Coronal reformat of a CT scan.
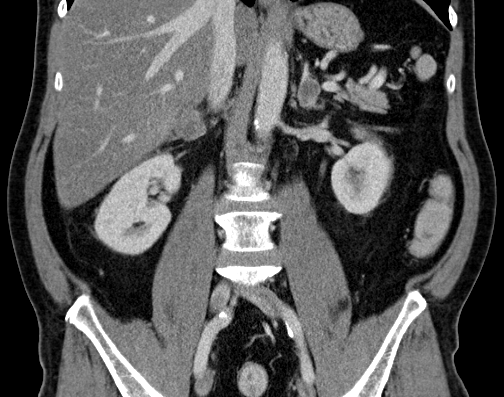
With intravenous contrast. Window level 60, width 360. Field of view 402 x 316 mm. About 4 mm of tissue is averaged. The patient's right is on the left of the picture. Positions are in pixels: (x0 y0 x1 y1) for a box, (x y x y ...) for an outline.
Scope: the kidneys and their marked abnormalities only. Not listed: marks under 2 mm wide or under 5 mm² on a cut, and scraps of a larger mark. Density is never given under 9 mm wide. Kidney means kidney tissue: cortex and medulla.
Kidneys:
Right kidney tissue: (93 152 182 257). Left kidney (329 125 393 216).
No focal abnormality is marked in either kidney on this image.